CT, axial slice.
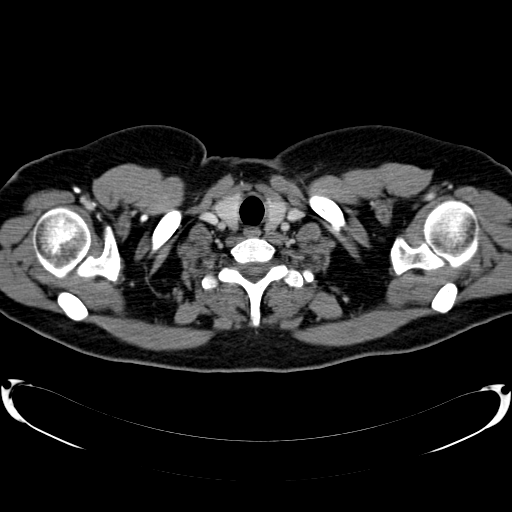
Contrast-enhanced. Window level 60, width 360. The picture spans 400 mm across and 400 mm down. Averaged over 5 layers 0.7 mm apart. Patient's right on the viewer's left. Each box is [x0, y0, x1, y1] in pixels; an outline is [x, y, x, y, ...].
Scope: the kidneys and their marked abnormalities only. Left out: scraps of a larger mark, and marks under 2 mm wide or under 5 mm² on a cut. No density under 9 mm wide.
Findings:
No kidney is on this slice, which lies about 29 cm above the level of the kidneys.